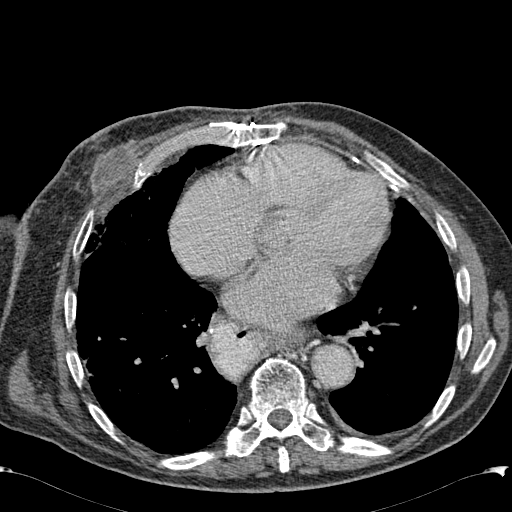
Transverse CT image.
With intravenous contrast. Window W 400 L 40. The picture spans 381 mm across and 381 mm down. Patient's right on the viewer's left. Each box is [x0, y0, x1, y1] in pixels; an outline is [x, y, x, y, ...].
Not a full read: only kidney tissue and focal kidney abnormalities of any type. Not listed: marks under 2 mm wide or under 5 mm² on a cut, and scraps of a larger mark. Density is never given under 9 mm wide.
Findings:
No kidney is on this slice, which lies roughly 9 cm above the level of the kidneys.